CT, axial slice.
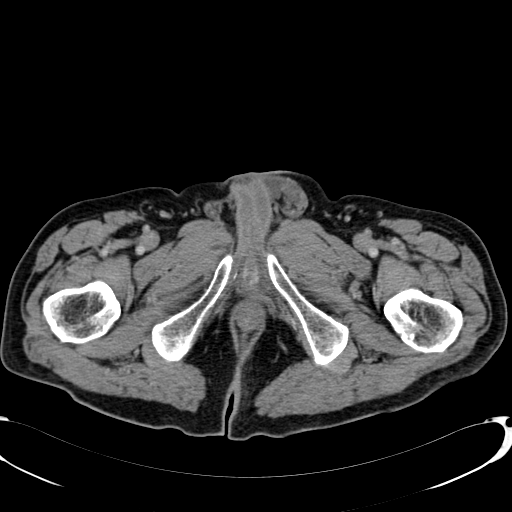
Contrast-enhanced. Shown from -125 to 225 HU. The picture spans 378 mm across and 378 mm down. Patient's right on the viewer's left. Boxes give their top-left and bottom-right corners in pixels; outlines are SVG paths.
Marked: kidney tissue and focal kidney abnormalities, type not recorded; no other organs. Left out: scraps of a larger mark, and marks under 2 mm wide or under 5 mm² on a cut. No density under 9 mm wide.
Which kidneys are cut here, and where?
No kidney is on this slice, which lies roughly 19 cm below the level of the kidneys.
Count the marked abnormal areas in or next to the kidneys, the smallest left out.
None.